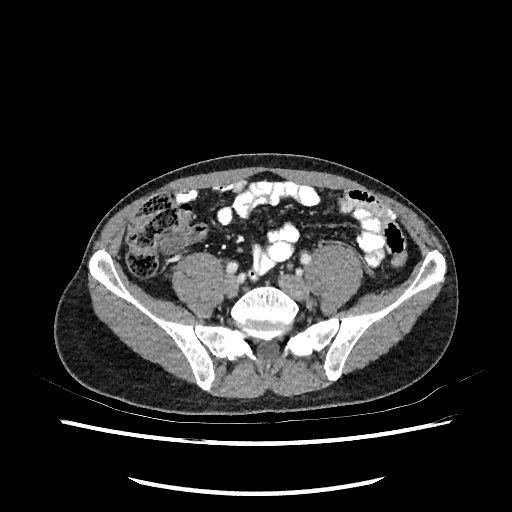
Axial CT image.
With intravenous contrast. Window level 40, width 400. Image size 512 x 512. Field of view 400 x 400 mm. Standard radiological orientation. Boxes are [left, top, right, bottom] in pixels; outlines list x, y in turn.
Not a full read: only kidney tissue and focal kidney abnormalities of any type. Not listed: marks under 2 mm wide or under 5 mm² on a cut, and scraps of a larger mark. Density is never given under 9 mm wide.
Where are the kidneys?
The slice lies below the level of the kidneys, by about 7 cm; no kidney tissue is cut.
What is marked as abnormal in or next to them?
None.